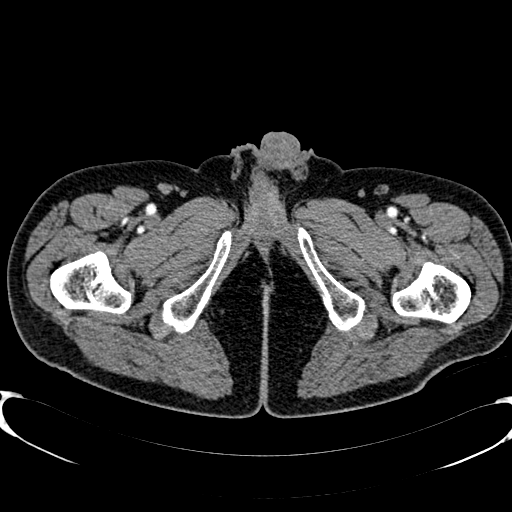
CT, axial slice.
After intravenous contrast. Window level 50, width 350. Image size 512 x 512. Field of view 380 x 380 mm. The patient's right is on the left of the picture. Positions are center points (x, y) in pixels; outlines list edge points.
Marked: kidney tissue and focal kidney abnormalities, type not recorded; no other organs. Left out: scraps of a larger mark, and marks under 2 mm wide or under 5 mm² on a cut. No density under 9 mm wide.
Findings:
The slice lies below the level of the kidneys, by about 25 cm; no kidney tissue is cut.